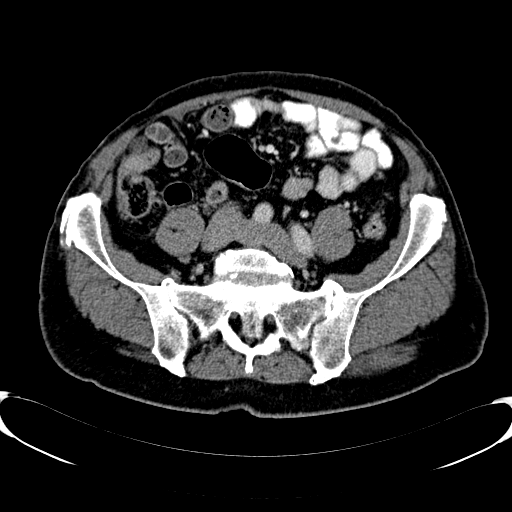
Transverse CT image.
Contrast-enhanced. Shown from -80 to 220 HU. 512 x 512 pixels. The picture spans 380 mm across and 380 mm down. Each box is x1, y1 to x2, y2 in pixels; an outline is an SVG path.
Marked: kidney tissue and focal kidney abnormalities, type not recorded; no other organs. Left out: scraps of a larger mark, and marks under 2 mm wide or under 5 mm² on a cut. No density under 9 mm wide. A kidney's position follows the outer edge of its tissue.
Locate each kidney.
No kidney is on this slice, which lies about 5 cm below the level of the kidneys.
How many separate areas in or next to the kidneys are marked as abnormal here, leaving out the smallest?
None.